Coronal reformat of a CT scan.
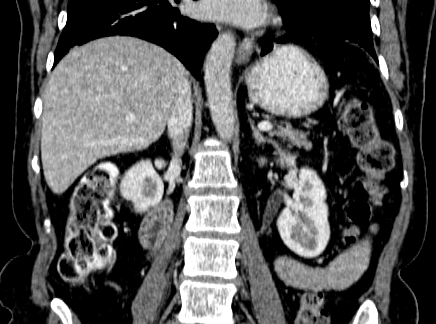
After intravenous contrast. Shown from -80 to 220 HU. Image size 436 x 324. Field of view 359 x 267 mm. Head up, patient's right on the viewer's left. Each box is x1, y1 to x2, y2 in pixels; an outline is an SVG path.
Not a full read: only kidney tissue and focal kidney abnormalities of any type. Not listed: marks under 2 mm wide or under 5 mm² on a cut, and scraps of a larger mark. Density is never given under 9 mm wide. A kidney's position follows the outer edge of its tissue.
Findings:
Right kidney tissue: outline M142 160H149L156 172L160 175L163 184V193L161 200L157 202L155 207L150 208L148 211L144 213H140L138 211H135L133 205L123 198L121 193V182L123 175L135 164Z. Left kidney tissue: in two parts, outline M303 167H309L316 171L326 188V203L328 207L330 238L328 240L325 251L315 258H303L294 253L283 242L279 229L277 227V219L282 211L286 206H289L293 201V191L298 184L299 171Z and outline M280 153H288L291 155L296 161V167L294 169H288L286 167H282L280 164L281 161Z.
No focal abnormality is marked in either kidney on this image.